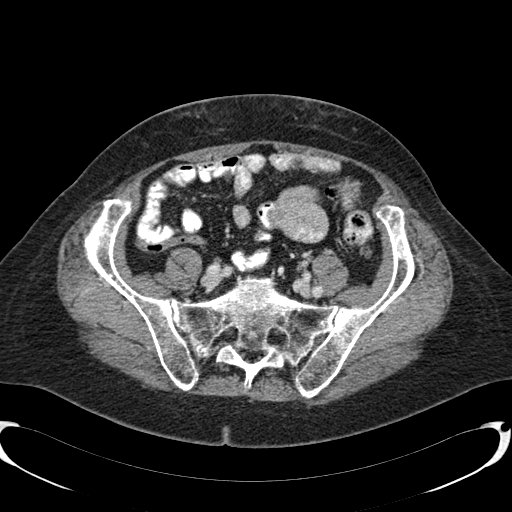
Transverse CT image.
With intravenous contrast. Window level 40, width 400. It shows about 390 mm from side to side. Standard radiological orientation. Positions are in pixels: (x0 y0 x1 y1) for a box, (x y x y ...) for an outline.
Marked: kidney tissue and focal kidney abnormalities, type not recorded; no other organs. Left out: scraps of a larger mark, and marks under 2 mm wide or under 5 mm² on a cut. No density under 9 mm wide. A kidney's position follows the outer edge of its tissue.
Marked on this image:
This slice is about 7 cm below the level of the kidney and shows no kidney.